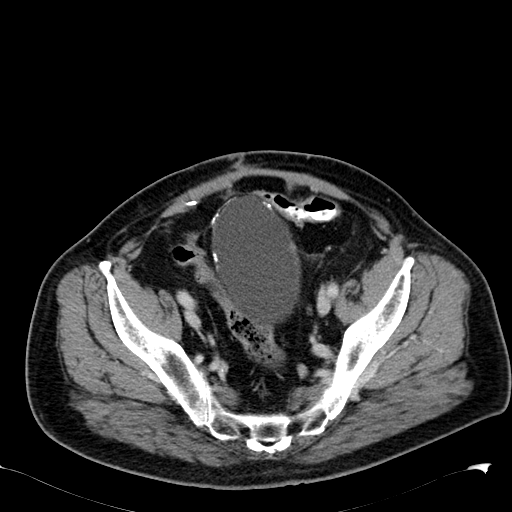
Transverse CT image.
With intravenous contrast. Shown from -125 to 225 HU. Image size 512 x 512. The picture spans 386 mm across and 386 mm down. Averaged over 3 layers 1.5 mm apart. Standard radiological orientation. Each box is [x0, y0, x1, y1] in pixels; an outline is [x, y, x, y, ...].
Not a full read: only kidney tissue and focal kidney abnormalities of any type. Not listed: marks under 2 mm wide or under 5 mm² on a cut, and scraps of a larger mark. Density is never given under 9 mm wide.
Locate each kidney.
No kidney is on this slice, which lies about 9 cm below the level of the kidney.
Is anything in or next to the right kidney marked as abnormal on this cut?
No.
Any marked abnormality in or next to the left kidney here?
No.